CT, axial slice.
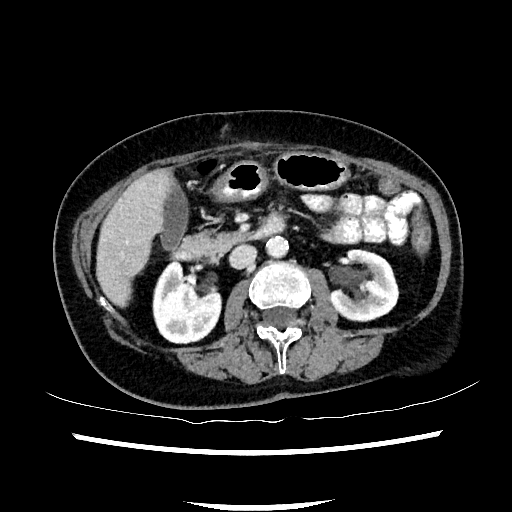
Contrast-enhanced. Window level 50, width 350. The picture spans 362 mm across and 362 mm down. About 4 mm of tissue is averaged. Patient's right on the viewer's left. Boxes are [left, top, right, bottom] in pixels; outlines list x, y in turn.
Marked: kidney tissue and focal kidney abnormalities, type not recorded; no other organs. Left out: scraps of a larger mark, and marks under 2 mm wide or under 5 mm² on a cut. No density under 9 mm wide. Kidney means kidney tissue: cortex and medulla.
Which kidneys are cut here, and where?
Right kidney tissue: outline [171, 263, 179, 263, 183, 283, 188, 285, 195, 292, 195, 296, 199, 300, 202, 300, 206, 296, 214, 293, 221, 294, 222, 299, 218, 321, 211, 332, 199, 340, 186, 344, 171, 343, 167, 339, 165, 339, 160, 333, 158, 325, 156, 324, 156, 318, 154, 316, 154, 298, 156, 294, 156, 289, 163, 273], cut through its interpolar region. Left kidney tissue: outline [349, 250, 350, 252, 351, 250, 362, 250, 376, 254, 385, 259, 392, 269, 393, 276, 395, 277, 395, 281, 397, 282, 399, 292, 398, 299, 395, 307, 391, 311, 379, 318, 367, 321, 355, 321, 347, 319, 341, 315, 332, 302, 331, 296, 332, 293, 335, 291, 341, 291, 344, 295, 353, 300, 356, 304, 364, 304, 367, 301, 369, 290, 365, 287, 365, 284, 370, 282, 374, 278, 373, 271, 365, 263, 358, 263, 354, 261, 352, 262, 348, 256]; the slice crosses its interpolar region.
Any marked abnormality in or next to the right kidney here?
No. The right kidney shows no marked lesion here.
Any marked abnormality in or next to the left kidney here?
No. No lesion is recorded in the left kidney on this cut.